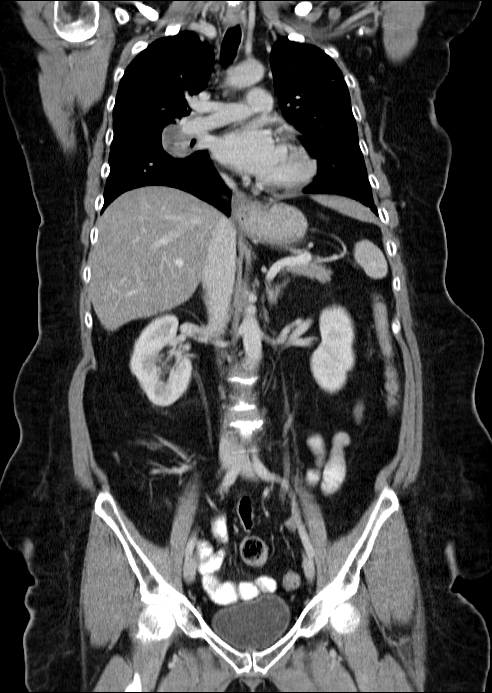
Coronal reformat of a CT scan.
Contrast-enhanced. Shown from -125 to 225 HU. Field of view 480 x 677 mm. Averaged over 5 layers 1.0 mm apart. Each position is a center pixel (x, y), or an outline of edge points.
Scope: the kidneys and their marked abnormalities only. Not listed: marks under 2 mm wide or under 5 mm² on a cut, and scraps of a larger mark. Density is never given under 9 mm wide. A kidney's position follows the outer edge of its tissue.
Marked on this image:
Right kidney tissue: outline (165, 315) (175, 316) (178, 319) (178, 328) (172, 341) (169, 342) (159, 353) (160, 360) (156, 364) (159, 366) (160, 370) (159, 377) (161, 380) (164, 380) (166, 382) (167, 380) (169, 377) (170, 369) (178, 364) (179, 355) (186, 356) (190, 361) (191, 376) (189, 378) (189, 382) (185, 388) (185, 391) (181, 396) (173, 403) (163, 406) (155, 404) (148, 397) (139, 379) (132, 370) (132, 359) (133, 350) (136, 348) (136, 345) (142, 333) (155, 320). Left kidney tissue: outline (328, 309) (341, 309) (351, 323) (352, 329) (352, 364) (345, 374) (344, 382) (340, 387) (335, 390) (326, 390) (319, 384) (314, 375) (311, 363) (314, 352) (318, 348) (323, 339) (320, 330) (320, 318) (322, 312).
No lesion is recorded in either kidney on this cut.